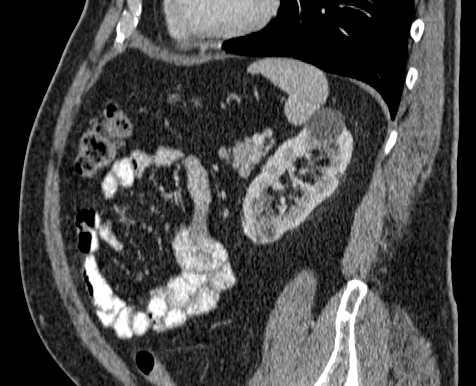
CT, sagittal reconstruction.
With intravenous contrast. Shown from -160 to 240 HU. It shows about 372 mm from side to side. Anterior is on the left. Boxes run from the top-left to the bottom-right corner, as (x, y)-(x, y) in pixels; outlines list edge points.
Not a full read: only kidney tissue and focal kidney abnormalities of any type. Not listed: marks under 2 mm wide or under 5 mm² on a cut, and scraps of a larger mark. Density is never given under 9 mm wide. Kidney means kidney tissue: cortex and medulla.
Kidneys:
Left kidney tissue: outline (305, 125) (308, 136) (312, 140) (323, 142) (325, 144) (332, 144) (336, 140) (338, 140) (343, 135) (344, 128) (348, 128) (353, 138) (353, 146) (352, 155) (347, 166) (347, 169) (343, 174) (338, 171) (336, 173) (335, 177) (338, 181) (338, 185) (335, 190) (308, 216) (296, 230) (290, 230) (282, 238) (275, 240) (274, 235) (277, 233) (276, 229) (262, 229) (262, 235) (258, 234) (256, 236) (256, 240) (258, 243) (257, 244) (244, 234) (243, 230) (243, 205) (247, 192) (253, 180) (262, 171) (262, 169) (271, 157) (285, 142) (290, 138) (293, 138).
The left kidney has a focal lesion of 6 x 4 mm, anterior lower third, at (250, 197)-(260, 205). The left kidney has a focal lesion of 18 x 13 mm, lower third, at (255, 227)-(279, 243); average density 10 HU, darker than the nearby kidney tissue (about 85 HU). The left kidney has a focal lesion of 32 x 28 mm, upper third, outline (322, 109) (333, 109) (345, 118) (346, 126) (344, 134) (334, 144) (323, 144) (321, 142) (316, 142) (314, 140) (311, 140) (308, 138) (306, 132) (306, 125) (313, 118) (315, 113); average density 5 HU, darker than the nearby kidney tissue (about 80 HU). 9 x 5 mm focal lesion of the left kidney, posterior part, at (334, 170)-(343, 183).